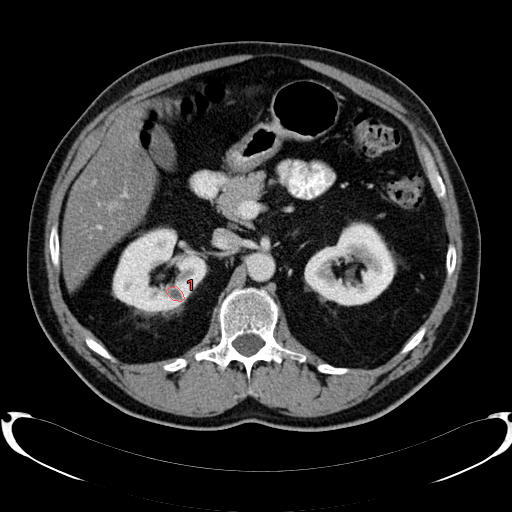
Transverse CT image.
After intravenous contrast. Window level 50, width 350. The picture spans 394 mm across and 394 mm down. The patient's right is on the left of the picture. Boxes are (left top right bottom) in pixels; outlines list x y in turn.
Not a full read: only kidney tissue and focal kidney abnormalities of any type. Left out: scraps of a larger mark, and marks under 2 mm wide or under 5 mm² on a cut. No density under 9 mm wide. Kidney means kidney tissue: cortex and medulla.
Right kidney tissue: outline (161 229 175 230 177 232 178 240 171 258 164 264 152 270 149 277 149 284 151 287 159 287 161 289 167 283 172 284 180 272 179 263 184 255 197 257 205 261 207 265 207 271 206 276 193 289 187 297 187 299 180 305 173 309 166 309 159 312 149 312 135 308 120 300 114 293 113 276 115 274 122 253 133 241 148 233). Left kidney tissue: outline (353 225 369 225 374 228 393 259 394 272 391 282 378 297 363 304 344 306 333 302 325 298 321 294 315 292 306 280 305 268 319 251 331 246 337 246 338 241 345 229).
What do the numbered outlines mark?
1. 13 x 8 mm focal abnormality of the right kidney, posteromedial part.